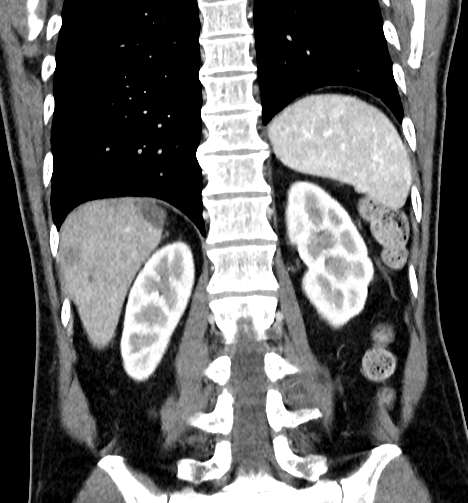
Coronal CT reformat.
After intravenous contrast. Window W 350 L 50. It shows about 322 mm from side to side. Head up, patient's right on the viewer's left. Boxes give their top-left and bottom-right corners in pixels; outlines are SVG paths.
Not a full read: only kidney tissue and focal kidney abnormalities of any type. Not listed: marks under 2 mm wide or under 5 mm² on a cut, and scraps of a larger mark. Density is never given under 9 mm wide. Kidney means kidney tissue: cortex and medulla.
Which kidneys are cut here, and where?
Right kidney tissue: outline M173 240L183 241L191 251L194 267L192 290L181 318L170 336L166 349L153 373L144 380H137L132 378L126 372L121 354V339L122 331L124 328L126 305L129 300L130 293L136 279L146 263L155 252L160 250L163 246Z. Left kidney tissue: outline M297 181H308L316 184L327 192L343 207L361 236L366 246L368 257L373 265L374 273L372 280L368 286V294L362 310L341 326H333L329 323L318 312L304 290L303 280L307 270V266L302 261L296 247L289 238L286 218L288 194L293 183Z.
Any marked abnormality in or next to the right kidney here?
No. No focal abnormality is marked in the right kidney on this image.
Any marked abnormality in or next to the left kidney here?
No. No abnormality is recorded in the left kidney on this cut.